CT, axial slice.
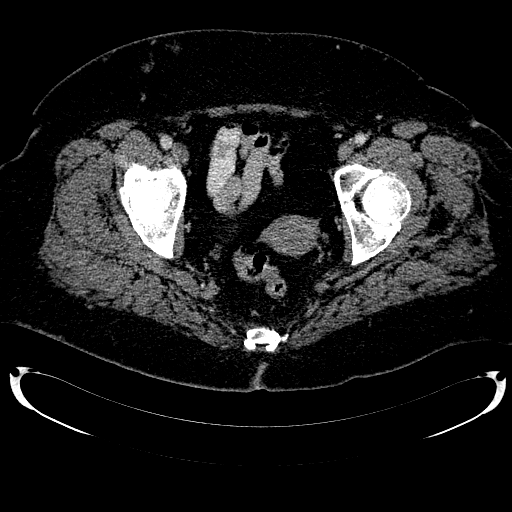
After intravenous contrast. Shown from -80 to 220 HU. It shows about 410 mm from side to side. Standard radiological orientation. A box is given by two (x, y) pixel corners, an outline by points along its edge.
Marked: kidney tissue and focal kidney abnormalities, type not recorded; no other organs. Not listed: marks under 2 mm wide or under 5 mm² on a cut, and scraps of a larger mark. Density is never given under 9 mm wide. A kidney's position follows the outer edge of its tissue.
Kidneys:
No kidney is on this slice, which lies about 13 cm below the level of the kidney.